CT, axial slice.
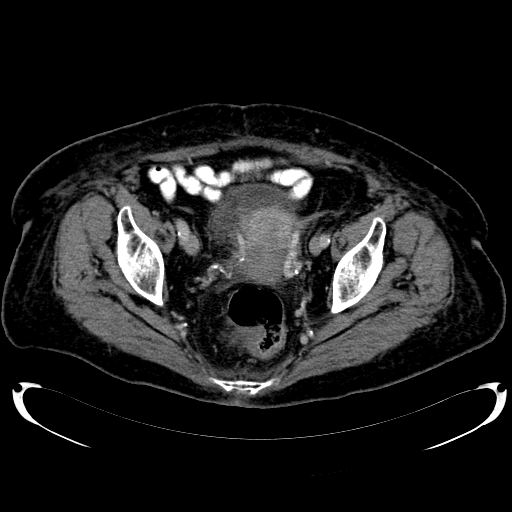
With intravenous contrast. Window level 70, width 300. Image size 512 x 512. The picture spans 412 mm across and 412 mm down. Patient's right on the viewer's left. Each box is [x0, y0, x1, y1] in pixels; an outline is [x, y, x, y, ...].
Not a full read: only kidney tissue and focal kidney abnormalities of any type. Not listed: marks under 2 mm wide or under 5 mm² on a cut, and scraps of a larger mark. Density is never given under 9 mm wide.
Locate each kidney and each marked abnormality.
The slice lies below the level of the kidneys, by roughly 12 cm; no kidney tissue is cut.